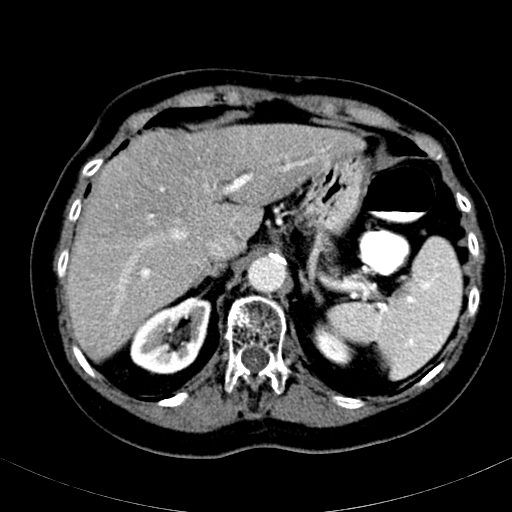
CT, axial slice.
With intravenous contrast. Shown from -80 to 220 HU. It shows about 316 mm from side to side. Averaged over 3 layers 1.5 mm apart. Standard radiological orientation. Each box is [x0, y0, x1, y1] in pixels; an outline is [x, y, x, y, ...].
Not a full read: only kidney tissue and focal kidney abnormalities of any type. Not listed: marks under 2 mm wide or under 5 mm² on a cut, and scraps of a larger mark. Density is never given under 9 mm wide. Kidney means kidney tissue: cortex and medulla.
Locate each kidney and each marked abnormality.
The right renal parenchyma is at [129, 296, 212, 376]. Left kidney tissue: [314, 324, 352, 365]; the slice crosses its upper pole.
No focal abnormality is recorded in either kidney on this cut.